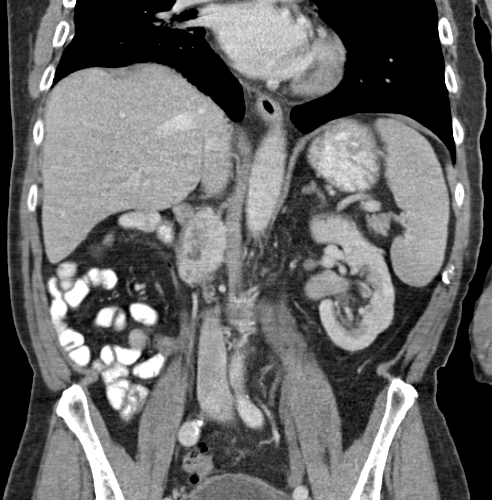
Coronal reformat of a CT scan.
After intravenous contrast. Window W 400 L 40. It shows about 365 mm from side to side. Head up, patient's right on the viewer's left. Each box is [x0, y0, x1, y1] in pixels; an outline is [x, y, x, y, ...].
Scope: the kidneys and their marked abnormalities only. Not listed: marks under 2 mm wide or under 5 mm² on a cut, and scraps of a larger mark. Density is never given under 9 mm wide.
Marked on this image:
Right kidney tissue: outline [201, 208, 212, 209, 225, 223, 227, 233, 227, 245, 221, 257, 216, 275, 210, 280, 193, 283, 184, 281, 180, 275, 178, 252, 185, 225], as outlined; it is close to the midline and possibly not kidney. Left kidney tissue: outline [331, 218, 340, 218, 353, 224, 368, 242, 377, 247, 382, 252, 391, 276, 395, 292, 394, 317, 391, 323, 386, 330, 378, 335, 376, 339, 363, 350, 348, 351, 337, 346, 326, 333, 321, 321, 320, 305, 323, 301, 331, 300, 337, 306, 336, 312, 340, 321, 348, 325, 353, 325, 357, 323, 360, 320, 361, 315, 367, 311, 368, 305, 371, 301, 372, 294, 372, 290, 369, 282, 363, 276, 357, 275, 351, 270, 346, 260, 345, 253, 339, 245, 318, 243, 312, 237, 310, 226, 313, 220].
No focal abnormality is marked in either kidney on this image.